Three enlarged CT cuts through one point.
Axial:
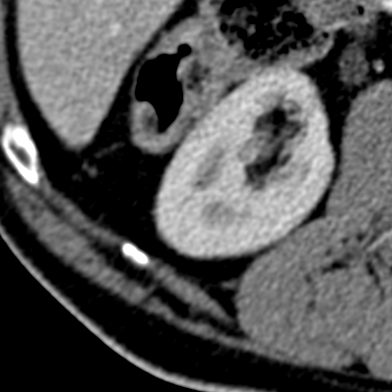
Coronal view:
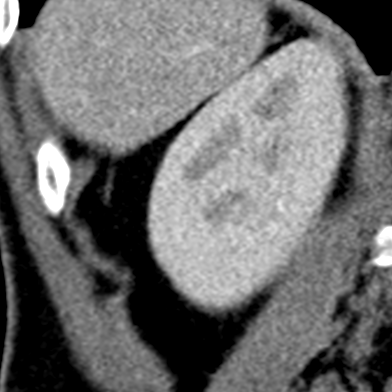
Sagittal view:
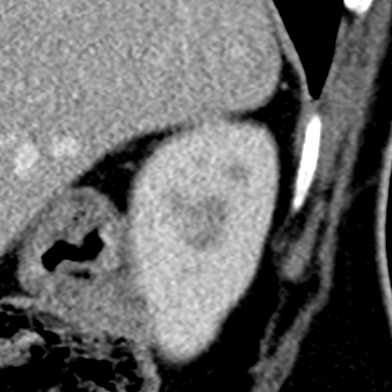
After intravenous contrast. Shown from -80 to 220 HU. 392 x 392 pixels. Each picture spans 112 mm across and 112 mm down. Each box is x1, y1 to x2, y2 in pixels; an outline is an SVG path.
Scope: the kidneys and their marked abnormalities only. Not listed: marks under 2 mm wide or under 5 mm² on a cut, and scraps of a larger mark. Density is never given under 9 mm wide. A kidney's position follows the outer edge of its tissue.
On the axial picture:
The right renal parenchyma is at x1=153 y1=61 x2=335 y2=259.
No focal abnormality is marked in the right kidney on this image.
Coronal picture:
Right kidney x1=144 y1=37 x2=350 y2=310.
No focal abnormality is marked in the right kidney on this image.
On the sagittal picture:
Right kidney tissue: x1=125 y1=119 x2=281 y2=360.
The right kidney shows no marked focal lesion here.